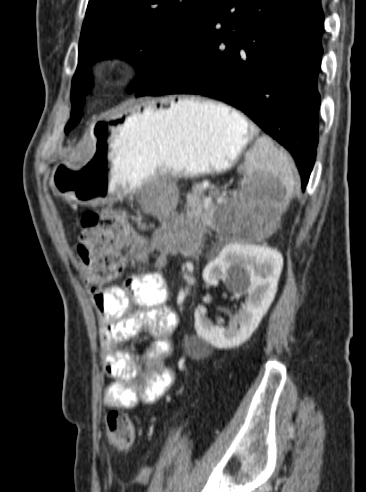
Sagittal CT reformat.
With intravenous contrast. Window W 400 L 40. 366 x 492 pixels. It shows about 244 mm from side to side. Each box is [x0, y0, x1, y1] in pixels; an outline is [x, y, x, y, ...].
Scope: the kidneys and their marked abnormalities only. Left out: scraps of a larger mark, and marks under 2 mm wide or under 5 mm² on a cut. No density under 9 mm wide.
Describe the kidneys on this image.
Left kidney tissue: outline [234, 243, 247, 243, 249, 245, 267, 245, 269, 247, 272, 247, 279, 254, 283, 255, 284, 265, 274, 299, 271, 302, 267, 312, 262, 318, 259, 326, 252, 333, 246, 343, 240, 344, 238, 348, 224, 348, 222, 350, 211, 350, 210, 345, 202, 339, 200, 339, 195, 334, 195, 308, 198, 306, 205, 308, 207, 317, 214, 323, 225, 323, 234, 315, 243, 302, 246, 297, 246, 296, 243, 293, 248, 286, 250, 277, 248, 271, 237, 263, 232, 263, 227, 268, 226, 271, 228, 278, 226, 283, 220, 281, 216, 285, 207, 285, 203, 277, 204, 270, 208, 263, 224, 247, 227, 245, 232, 245].
21 by 16 mm focal lesion of the left kidney, anterior lower pole, at [182, 334, 212, 360]; average density 10 HU, near water density, lower than the kidney tissue beside it (about 145 HU). Focal lesion of the left kidney, 20 by 18 mm, at [224, 262, 251, 293]; about 20 HU inside, close to water in density.
Summary: two marked focal lesions.